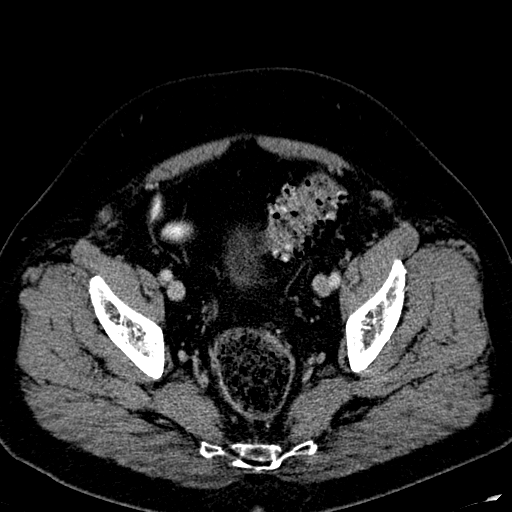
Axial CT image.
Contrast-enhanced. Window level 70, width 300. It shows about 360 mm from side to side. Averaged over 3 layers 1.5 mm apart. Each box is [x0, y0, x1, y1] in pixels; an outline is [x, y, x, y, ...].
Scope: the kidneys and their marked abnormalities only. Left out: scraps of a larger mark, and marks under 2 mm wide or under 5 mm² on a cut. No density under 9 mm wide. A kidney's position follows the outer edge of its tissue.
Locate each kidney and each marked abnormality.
The slice lies below the level of the kidneys, by roughly 14 cm; no kidney tissue is cut.